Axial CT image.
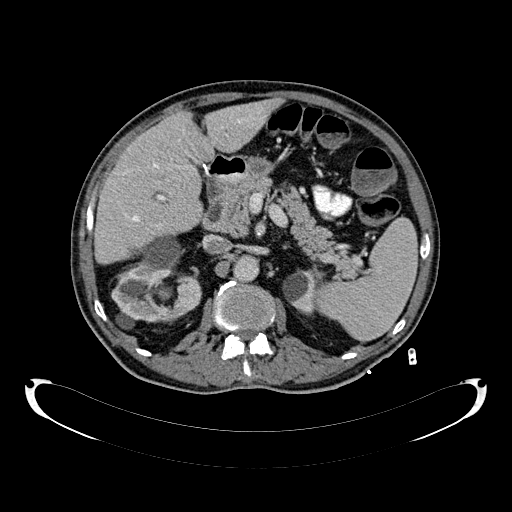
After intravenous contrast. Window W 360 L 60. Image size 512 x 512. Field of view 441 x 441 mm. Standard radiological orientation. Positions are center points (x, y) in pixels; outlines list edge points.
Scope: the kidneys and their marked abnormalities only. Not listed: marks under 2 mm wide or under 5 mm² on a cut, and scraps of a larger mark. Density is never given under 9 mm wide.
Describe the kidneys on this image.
Right kidney tissue: outline (139, 261) (145, 266) (149, 267) (171, 268) (170, 274) (160, 281) (156, 283) (150, 283) (148, 285) (149, 298) (153, 303) (159, 307) (168, 310) (172, 309) (179, 300) (179, 291) (182, 278) (186, 277) (195, 281) (199, 286) (201, 298) (197, 307) (177, 319) (157, 323) (138, 321) (124, 313) (112, 299) (113, 288) (114, 289) (116, 287) (118, 279) (119, 280) (127, 270) (135, 266). Left kidney tissue: outline (300, 269) (310, 269) (319, 275) (318, 292) (315, 306) (314, 309) (311, 312) (308, 313) (303, 313) (299, 311) (289, 303) (289, 301) (295, 301) (301, 297) (306, 292) (308, 288) (308, 280) (304, 275) (299, 272), cut through its upper pole.
The right kidney has a lesion of 19 x 13 mm, posterolateral part, at center (125, 321); average density 10 HU, close to water in density. The right kidney has a lesion of 21 x 16 mm, lateral part, at center (132, 289); about 10 HU inside, close to water in density. 36 x 29 mm lesion of the right kidney, anterior part, at center (161, 251); average density 15 HU, close to water in density, hypodense to the adjacent parenchyma (90 HU). The left kidney has a lesion of 27 x 22 mm, medial part, at center (295, 286); attenuation near 0 HU, close to water in density.
Impression: four marked lesions on this image; the largest, on the right, measures 36 x 29 mm.